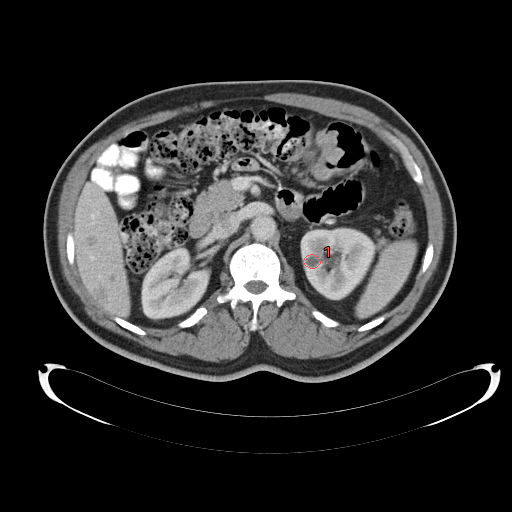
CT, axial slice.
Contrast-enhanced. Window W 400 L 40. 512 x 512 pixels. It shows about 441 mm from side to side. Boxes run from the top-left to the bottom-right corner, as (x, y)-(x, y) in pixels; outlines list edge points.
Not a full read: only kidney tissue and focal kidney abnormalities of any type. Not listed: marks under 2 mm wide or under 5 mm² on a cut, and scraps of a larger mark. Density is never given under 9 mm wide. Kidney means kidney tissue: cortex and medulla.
Right kidney (140, 246)-(211, 321), at the level of its mid portion. Left kidney tissue: outline (339, 229) (351, 229) (365, 234) (374, 245) (374, 255) (372, 262) (365, 275) (351, 293) (342, 299) (336, 300) (326, 297) (319, 293) (308, 280) (303, 262) (311, 267) (314, 267) (319, 263) (319, 262) (313, 256) (308, 257) (305, 261) (302, 260) (301, 241) (305, 234) (309, 231) (332, 231); the slice crosses its upper pole.
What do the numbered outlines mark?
1. Abnormality of the left kidney, medial part, 12 by 9 mm, attenuation near 20 HU, close to water in density.